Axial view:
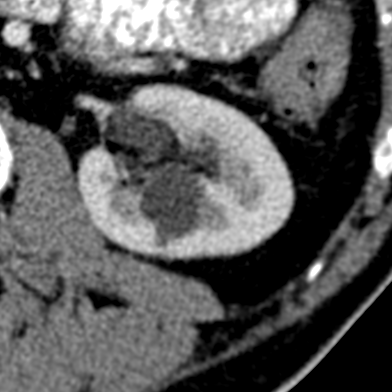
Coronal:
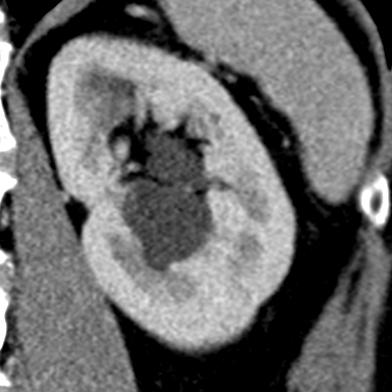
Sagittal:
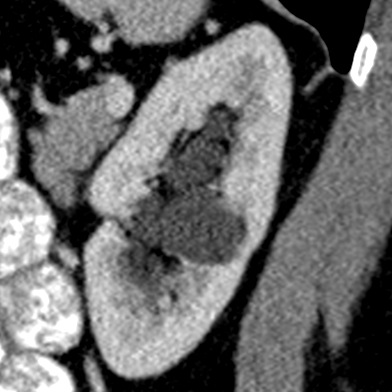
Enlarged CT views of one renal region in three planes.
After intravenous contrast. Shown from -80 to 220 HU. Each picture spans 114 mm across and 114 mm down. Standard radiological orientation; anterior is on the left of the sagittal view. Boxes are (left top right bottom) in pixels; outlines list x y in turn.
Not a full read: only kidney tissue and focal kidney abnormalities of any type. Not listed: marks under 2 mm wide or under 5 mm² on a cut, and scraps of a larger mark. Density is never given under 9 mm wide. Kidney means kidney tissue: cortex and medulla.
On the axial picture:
The left renal parenchyma is at (76 84 299 258).
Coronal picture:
The left renal parenchyma is at (43 34 301 353).
Left renal abnormality, at (94 76 127 91); seen only at its margin on this cut.
Left renal abnormality, at point (169, 245); marked on only a few slices.
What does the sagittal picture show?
The left renal parenchyma is at (80 19 296 384).
- Abnormality of the left kidney, at point (197, 245); marked on only a few slices.